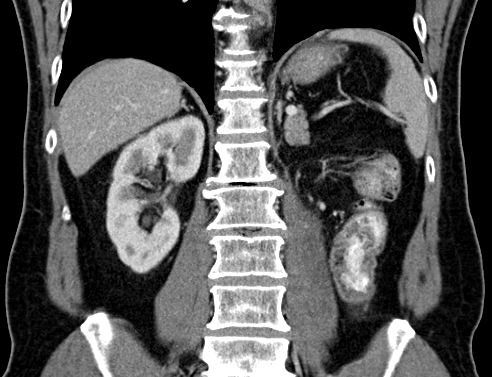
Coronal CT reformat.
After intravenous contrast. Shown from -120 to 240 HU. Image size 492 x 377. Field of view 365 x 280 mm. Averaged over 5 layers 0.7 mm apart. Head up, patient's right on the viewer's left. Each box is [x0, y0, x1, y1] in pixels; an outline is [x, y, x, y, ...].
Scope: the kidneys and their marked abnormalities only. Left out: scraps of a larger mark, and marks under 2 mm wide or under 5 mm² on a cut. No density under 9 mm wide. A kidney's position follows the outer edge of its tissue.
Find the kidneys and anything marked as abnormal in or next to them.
Right kidney tissue: outline [188, 116, 194, 116, 199, 119, 203, 125, 205, 132, 203, 152, 201, 155, 199, 166, 195, 174, 188, 180, 181, 182, 175, 181, 169, 174, 169, 158, 164, 153, 162, 153, 158, 156, 152, 168, 140, 169, 136, 174, 136, 176, 140, 179, 140, 182, 136, 184, 134, 187, 138, 192, 137, 197, 144, 201, 136, 214, 136, 219, 139, 226, 142, 229, 150, 232, 155, 224, 162, 218, 164, 213, 169, 209, 176, 213, 180, 221, 177, 240, 169, 252, 152, 269, 145, 272, 139, 272, 125, 263, 119, 256, 117, 246, 110, 236, 110, 233, 107, 228, 107, 198, 113, 183, 114, 172, 118, 161, 128, 145, 141, 136, 148, 134, 158, 126]. The left kidney is absent.
No focal abnormality is recorded in the right kidney on this cut.